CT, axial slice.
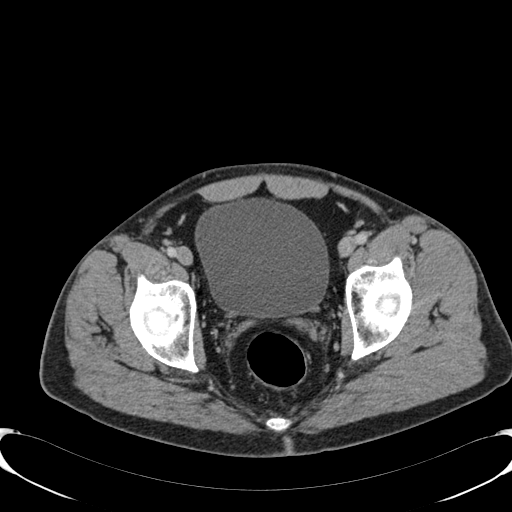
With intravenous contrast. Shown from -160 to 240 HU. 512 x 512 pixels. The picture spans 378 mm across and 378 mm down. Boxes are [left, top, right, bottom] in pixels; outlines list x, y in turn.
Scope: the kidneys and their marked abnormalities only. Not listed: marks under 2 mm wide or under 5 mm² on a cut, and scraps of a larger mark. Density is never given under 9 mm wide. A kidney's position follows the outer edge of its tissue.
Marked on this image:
No kidney is on this slice, which lies roughly 12 cm below the level of the kidney.